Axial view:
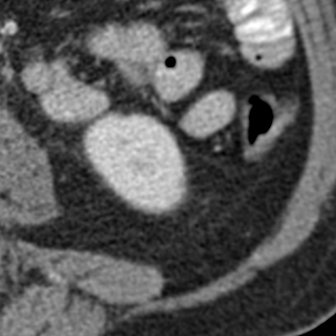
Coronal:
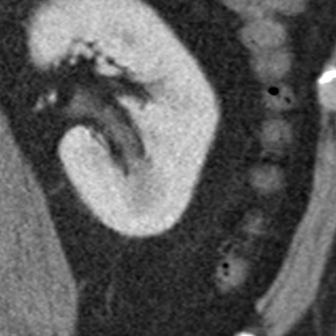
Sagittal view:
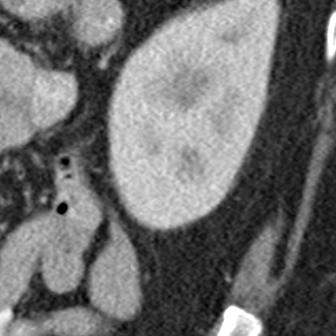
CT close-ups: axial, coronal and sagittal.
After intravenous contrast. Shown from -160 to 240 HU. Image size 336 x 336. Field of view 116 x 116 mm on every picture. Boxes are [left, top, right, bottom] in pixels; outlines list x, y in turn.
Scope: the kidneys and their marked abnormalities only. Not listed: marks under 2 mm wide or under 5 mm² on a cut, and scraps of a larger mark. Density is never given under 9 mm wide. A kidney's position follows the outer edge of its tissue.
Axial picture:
Left kidney tissue: [83, 112, 190, 216]; the slice crosses its lower pole.
The left kidney shows no marked abnormality here.
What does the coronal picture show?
Left kidney tissue: [26, 0, 223, 240].
No focal abnormality is marked in the left kidney on this image.
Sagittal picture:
Left kidney tissue: [105, 0, 283, 232].
No abnormality is recorded in the left kidney on this cut.